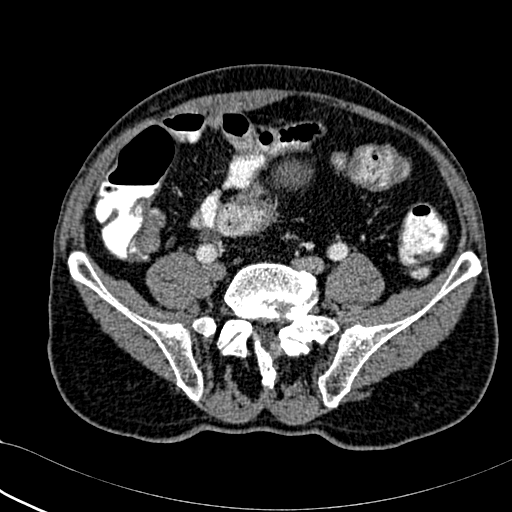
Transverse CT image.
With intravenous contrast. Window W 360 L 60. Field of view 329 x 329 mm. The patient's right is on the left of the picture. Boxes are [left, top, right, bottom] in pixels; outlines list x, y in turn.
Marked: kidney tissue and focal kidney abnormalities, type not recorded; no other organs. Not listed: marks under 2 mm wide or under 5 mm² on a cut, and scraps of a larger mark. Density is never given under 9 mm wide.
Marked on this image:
The slice lies below the level of the kidney, by roughly 6 cm; no kidney tissue is cut.